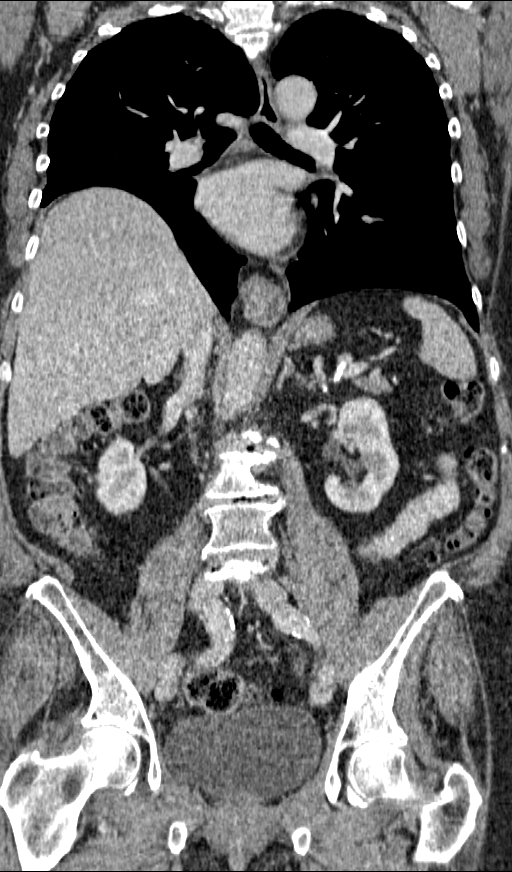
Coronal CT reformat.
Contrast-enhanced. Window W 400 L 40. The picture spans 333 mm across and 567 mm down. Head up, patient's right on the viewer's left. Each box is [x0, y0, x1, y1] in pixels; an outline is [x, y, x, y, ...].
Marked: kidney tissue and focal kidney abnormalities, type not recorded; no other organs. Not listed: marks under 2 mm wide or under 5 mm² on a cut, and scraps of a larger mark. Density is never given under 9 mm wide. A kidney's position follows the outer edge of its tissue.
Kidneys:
The right renal parenchyma is at [95, 436, 149, 519]. Left kidney tissue: [322, 397, 401, 516].
No focal abnormality is recorded in either kidney on this cut.